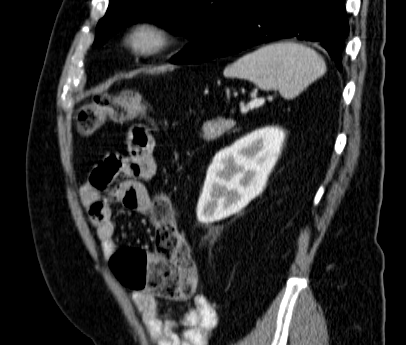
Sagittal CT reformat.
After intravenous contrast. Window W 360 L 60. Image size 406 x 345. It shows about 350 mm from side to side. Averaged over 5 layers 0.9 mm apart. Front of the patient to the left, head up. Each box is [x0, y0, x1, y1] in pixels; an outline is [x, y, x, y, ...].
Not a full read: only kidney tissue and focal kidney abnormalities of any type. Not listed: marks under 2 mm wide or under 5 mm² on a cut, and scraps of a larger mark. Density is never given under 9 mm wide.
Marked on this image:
Left kidney tissue: [194, 123, 288, 227].